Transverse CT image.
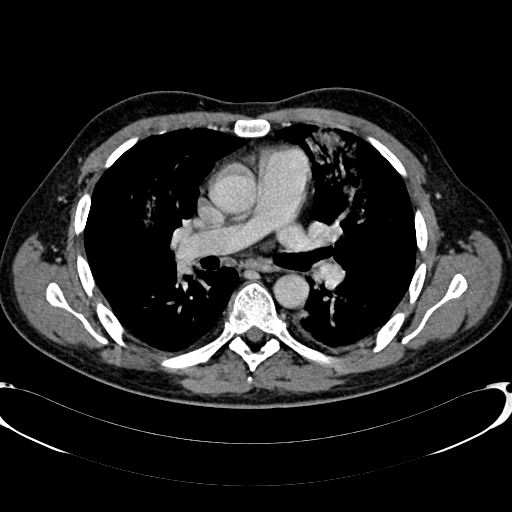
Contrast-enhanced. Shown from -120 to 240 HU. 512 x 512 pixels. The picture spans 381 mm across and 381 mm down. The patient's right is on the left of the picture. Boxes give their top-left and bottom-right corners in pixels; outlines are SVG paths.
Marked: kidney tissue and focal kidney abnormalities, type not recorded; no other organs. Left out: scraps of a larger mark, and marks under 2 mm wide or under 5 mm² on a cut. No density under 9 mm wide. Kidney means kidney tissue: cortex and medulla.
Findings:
The slice lies above the level of the kidneys, by about 13 cm; no kidney tissue is cut.